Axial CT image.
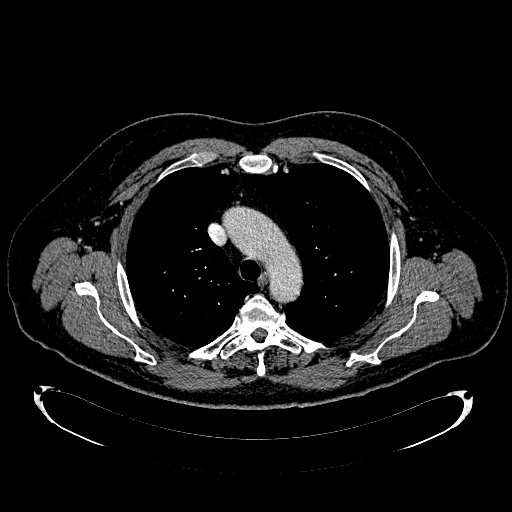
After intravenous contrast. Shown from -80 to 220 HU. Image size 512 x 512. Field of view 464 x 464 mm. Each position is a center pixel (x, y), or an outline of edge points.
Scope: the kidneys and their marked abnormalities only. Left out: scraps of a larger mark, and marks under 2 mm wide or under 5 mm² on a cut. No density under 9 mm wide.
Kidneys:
No kidney is on this slice, which lies about 21 cm above the level of the kidneys.